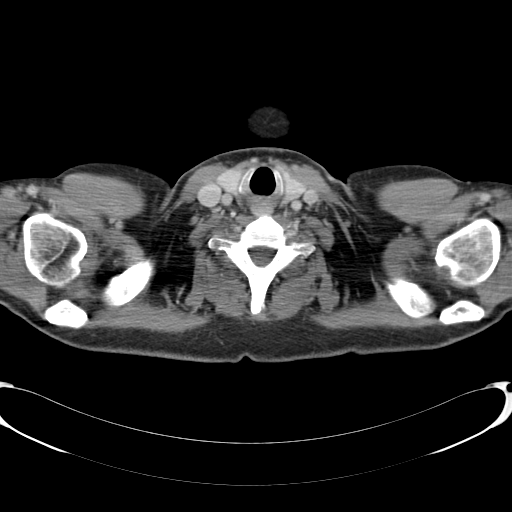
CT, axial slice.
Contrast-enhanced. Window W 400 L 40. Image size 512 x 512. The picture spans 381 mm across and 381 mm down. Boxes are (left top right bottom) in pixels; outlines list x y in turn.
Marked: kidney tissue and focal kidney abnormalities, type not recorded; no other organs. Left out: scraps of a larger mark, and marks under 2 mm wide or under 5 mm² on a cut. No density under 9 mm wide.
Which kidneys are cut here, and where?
This slice is roughly 26 cm above the level of the kidneys and shows no kidney.
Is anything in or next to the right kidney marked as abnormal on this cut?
No.
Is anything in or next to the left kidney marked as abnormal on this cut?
No.